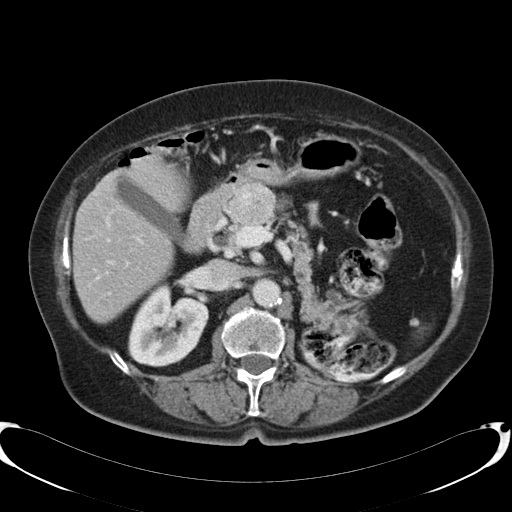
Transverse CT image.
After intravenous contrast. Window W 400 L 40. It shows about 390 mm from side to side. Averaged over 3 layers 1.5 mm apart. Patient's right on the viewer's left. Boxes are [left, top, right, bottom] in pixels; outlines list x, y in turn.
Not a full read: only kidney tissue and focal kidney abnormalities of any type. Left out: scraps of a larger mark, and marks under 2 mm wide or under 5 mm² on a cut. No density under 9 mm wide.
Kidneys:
Right kidney tissue: [127, 284, 211, 368]. The left kidney is absent.